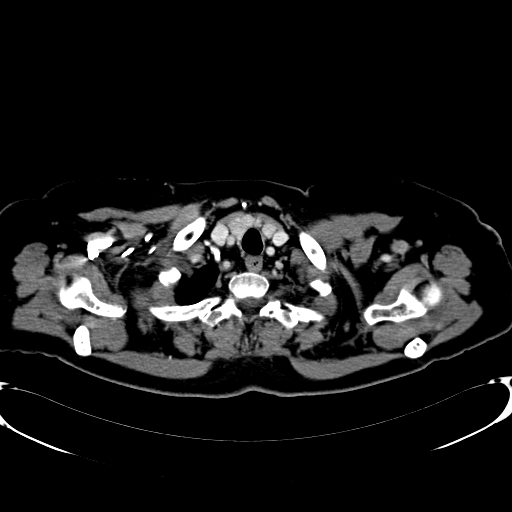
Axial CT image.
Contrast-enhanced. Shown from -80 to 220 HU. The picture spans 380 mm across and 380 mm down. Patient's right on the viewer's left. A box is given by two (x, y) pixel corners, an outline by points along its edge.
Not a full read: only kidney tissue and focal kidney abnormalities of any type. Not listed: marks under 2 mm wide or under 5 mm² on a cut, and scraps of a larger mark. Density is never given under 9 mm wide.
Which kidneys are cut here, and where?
The slice lies above the level of the kidney, by about 26 cm; no kidney tissue is cut.
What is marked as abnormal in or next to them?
None.